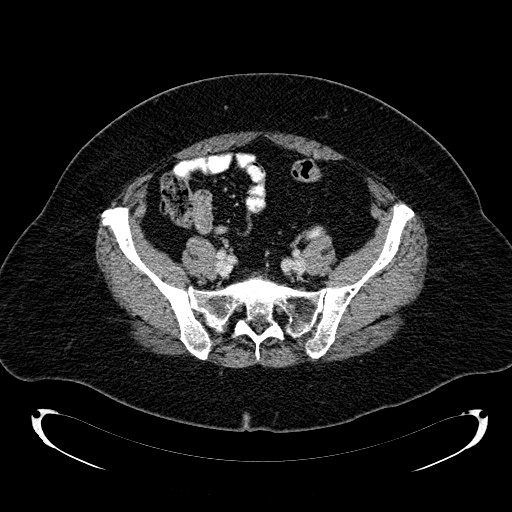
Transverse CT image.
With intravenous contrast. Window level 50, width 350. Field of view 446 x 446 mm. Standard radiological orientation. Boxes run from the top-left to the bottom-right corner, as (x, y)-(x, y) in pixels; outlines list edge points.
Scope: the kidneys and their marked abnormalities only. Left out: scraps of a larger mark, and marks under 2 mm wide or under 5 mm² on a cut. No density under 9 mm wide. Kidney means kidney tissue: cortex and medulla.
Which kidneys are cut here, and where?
This slice is about 7 cm below the level of the kidneys and shows no kidney.
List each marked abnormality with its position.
None.